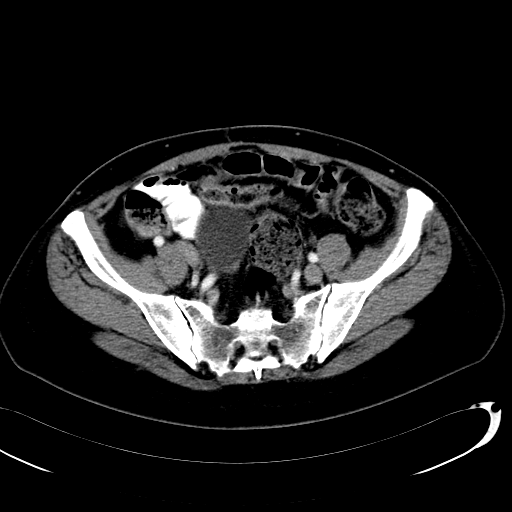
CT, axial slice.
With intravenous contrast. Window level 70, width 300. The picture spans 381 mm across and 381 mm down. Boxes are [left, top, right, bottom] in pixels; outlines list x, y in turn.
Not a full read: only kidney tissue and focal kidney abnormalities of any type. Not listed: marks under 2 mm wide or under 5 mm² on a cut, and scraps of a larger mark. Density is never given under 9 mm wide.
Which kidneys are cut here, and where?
The slice lies below the level of the kidneys, by roughly 8 cm; no kidney tissue is cut.
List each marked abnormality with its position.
None.